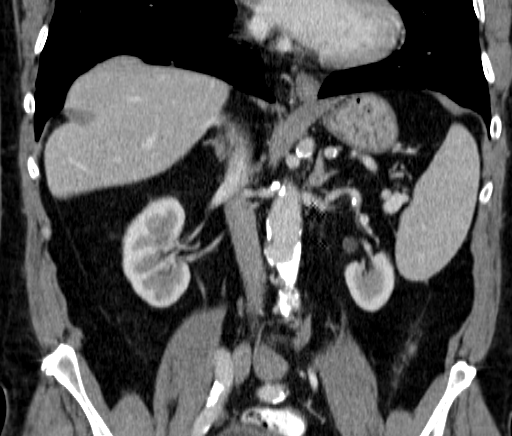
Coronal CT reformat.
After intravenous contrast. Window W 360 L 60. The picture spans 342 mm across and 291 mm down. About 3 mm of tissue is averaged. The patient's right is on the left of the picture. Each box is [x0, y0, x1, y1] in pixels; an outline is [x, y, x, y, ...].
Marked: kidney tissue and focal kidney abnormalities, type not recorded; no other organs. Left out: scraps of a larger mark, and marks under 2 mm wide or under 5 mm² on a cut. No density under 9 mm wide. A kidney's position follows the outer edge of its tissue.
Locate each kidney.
The right renal parenchyma is at [121, 195, 192, 310]. The left renal parenchyma is at [342, 252, 396, 314].
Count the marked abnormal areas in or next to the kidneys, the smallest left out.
None.
No focal abnormality is marked in either kidney on this image.